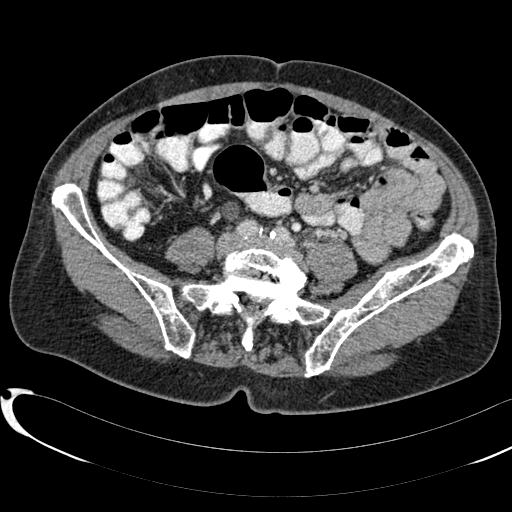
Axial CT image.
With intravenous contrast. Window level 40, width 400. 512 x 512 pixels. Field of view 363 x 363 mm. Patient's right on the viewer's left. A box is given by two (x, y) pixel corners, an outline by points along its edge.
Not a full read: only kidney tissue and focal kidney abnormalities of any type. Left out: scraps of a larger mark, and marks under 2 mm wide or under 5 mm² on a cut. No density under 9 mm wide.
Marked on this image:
This slice is less than 3 cm below the level of the kidneys and shows no kidney.